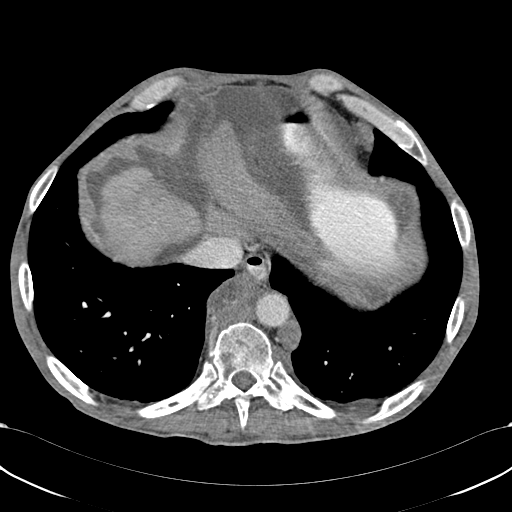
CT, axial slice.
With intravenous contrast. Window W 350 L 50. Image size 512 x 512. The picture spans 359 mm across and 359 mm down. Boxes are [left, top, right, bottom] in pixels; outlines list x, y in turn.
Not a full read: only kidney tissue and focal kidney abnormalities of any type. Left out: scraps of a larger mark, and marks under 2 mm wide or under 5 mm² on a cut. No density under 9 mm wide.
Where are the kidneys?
This slice is roughly 9 cm above the level of the kidney and shows no kidney.
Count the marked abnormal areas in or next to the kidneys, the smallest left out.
None.